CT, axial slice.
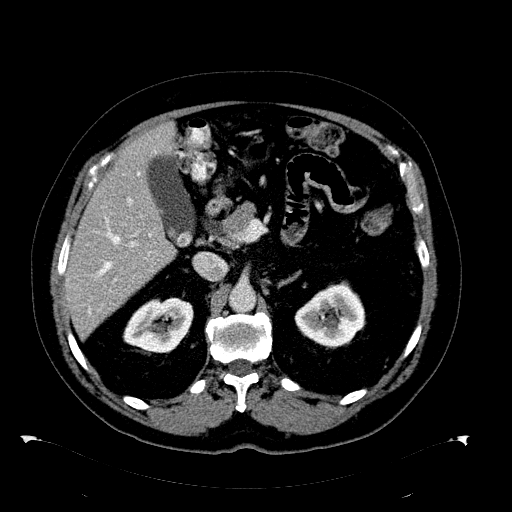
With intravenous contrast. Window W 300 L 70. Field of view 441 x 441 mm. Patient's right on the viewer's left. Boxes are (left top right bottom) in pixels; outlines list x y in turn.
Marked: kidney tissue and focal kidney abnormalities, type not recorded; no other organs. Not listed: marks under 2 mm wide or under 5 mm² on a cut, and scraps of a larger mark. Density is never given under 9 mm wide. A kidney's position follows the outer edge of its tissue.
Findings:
Right kidney tissue: outline (170 298 178 298 181 301 187 302 192 305 193 308 192 325 190 326 186 336 182 339 179 345 172 349 171 351 161 353 145 351 144 349 137 346 129 345 124 340 124 332 125 327 127 326 132 315 147 302 153 300 164 302 169 300). Left kidney tissue: outline (342 282 346 282 359 296 363 309 365 310 365 325 361 330 355 334 353 339 347 344 337 347 329 347 319 344 318 342 305 336 298 329 295 317 297 311 320 291 324 290 331 284 338 284).
No focal abnormality is marked in either kidney on this image.